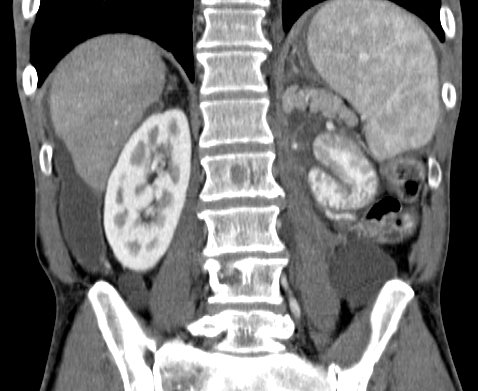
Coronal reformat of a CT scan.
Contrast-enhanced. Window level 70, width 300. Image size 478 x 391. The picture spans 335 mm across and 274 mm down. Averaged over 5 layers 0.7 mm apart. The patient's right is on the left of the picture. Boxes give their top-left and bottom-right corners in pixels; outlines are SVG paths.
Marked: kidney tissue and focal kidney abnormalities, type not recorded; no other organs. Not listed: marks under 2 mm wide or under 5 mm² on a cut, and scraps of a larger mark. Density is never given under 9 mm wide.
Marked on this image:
The right renal parenchyma is at x1=102 y1=106 x2=194 y2=274. The left kidney is absent.
The right kidney shows no marked abnormality here.